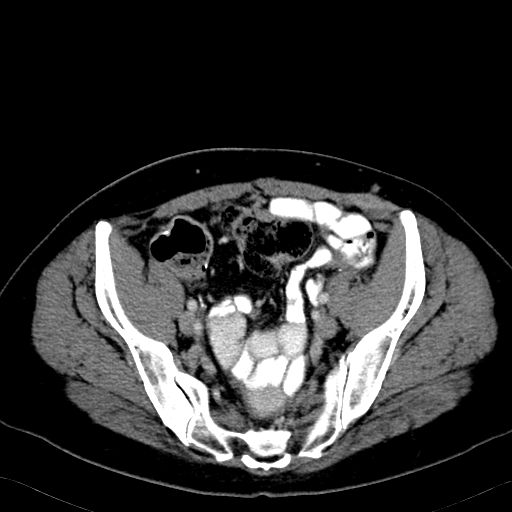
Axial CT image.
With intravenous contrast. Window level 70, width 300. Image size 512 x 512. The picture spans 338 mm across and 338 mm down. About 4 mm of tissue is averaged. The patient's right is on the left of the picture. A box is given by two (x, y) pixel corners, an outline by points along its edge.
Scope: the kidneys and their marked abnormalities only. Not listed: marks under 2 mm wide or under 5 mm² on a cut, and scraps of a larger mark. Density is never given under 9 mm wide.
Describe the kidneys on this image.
This slice is about 9 cm below the level of the kidneys and shows no kidney.